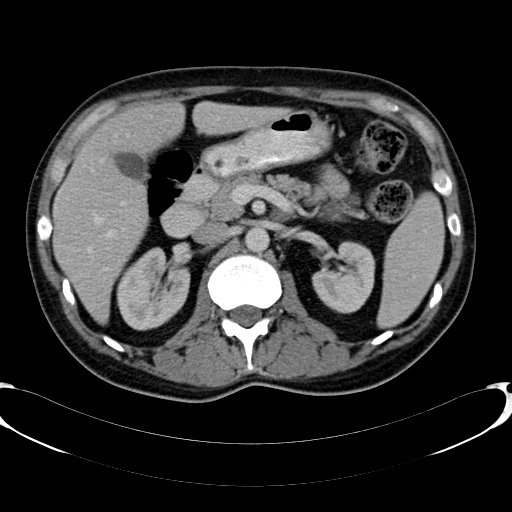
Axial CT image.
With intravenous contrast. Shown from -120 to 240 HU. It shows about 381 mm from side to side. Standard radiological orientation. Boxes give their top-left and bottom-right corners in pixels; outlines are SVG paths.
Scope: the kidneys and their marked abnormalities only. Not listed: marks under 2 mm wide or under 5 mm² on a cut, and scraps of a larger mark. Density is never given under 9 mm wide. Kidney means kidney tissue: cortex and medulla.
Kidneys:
Right kidney x1=116 y1=247 x2=192 y2=332. Left kidney x1=310 y1=239 x2=377 y2=315; the slice crosses its interpolar region.
No focal abnormality is marked in either kidney on this image.